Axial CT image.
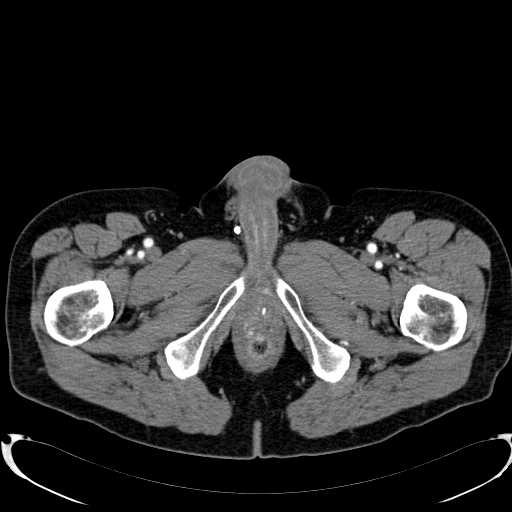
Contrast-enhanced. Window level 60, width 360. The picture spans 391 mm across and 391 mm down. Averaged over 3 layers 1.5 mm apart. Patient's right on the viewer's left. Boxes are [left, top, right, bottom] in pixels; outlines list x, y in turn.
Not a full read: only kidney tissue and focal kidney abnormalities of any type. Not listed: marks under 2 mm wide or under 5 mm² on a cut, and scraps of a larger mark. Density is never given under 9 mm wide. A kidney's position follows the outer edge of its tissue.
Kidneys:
The slice lies below the level of the kidney, by roughly 21 cm; no kidney tissue is cut.